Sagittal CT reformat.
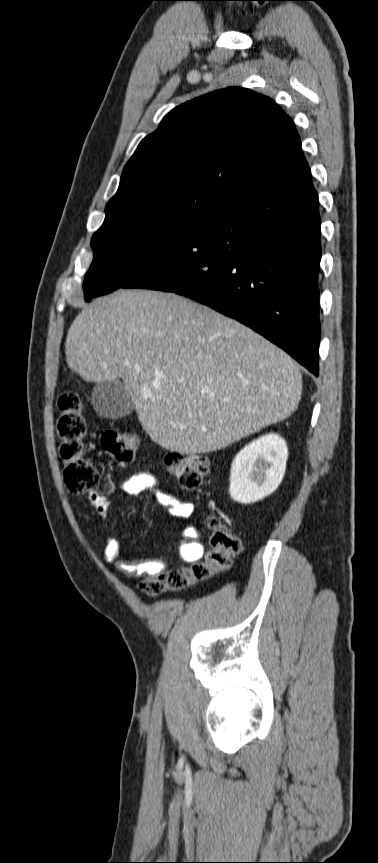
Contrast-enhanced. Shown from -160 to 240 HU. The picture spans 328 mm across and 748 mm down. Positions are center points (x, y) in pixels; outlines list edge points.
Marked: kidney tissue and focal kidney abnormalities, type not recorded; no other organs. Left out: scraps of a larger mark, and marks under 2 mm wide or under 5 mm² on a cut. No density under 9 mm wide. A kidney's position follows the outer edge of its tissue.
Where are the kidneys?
Right kidney tissue: outline (270, 432) (278, 432) (283, 438) (283, 440) (286, 442) (288, 448) (287, 465) (281, 483) (273, 493) (258, 502) (238, 503) (230, 496) (229, 491) (230, 467) (233, 464) (234, 457) (239, 450) (244, 448) (254, 439) (265, 436).
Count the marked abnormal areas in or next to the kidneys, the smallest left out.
None.
No focal abnormality is recorded in the right kidney on this cut.